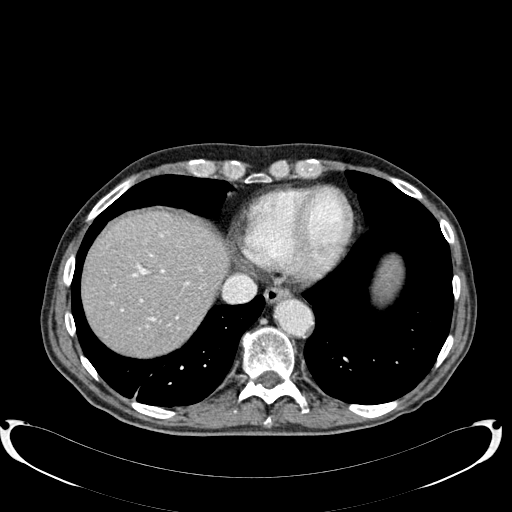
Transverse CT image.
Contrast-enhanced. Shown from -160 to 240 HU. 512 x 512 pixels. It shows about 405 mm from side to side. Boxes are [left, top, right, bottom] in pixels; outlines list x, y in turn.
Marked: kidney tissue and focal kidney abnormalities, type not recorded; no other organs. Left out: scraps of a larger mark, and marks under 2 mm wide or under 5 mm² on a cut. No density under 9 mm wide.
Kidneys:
This slice is roughly 8 cm above the level of the kidney and shows no kidney.